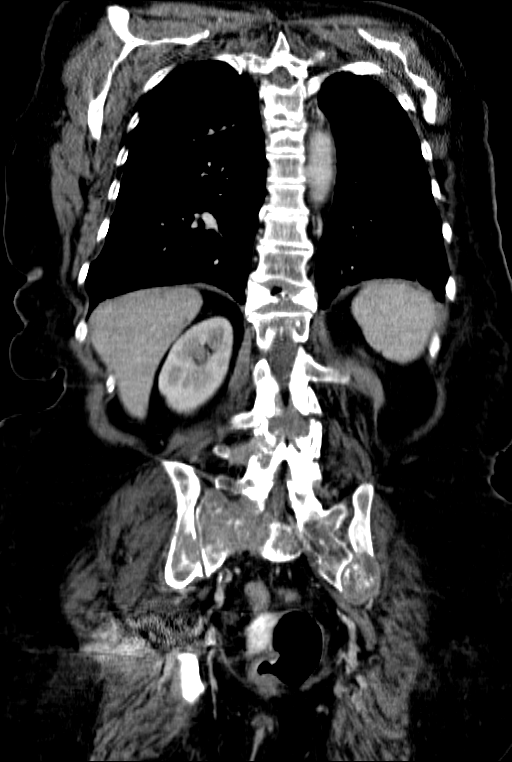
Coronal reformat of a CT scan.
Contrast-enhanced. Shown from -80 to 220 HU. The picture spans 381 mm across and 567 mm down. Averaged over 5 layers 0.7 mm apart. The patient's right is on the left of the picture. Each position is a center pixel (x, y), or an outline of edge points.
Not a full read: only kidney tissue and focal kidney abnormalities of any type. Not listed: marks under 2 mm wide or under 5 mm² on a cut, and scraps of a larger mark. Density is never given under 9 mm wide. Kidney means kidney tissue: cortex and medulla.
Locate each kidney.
Right kidney tissue: outline (220, 316) (224, 317) (231, 323) (233, 333) (233, 345) (229, 361) (229, 367) (222, 383) (216, 392) (204, 404) (188, 412) (175, 411) (169, 407) (167, 400) (160, 392) (158, 385) (160, 371) (170, 350) (176, 341) (192, 325) (199, 323) (205, 319). The left kidney is not seen on this cut.
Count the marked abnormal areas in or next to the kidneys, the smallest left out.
None.
No focal abnormality is recorded in the right kidney on this cut.